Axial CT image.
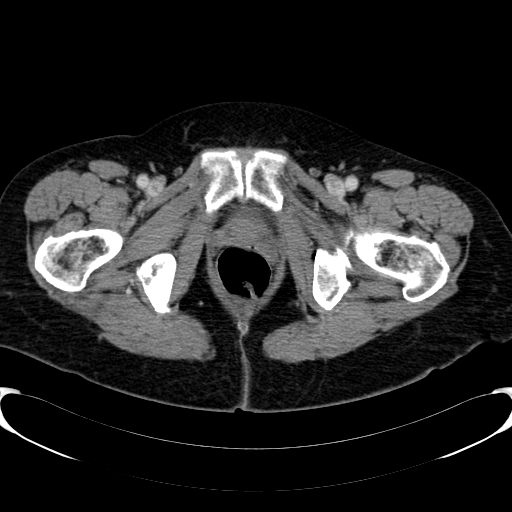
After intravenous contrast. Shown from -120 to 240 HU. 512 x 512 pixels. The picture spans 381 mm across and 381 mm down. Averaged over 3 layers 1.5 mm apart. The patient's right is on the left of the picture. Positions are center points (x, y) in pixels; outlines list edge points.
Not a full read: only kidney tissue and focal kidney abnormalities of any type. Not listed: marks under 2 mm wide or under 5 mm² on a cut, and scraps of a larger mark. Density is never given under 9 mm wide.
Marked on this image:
The slice lies below the level of the kidneys, by about 16 cm; no kidney tissue is cut.